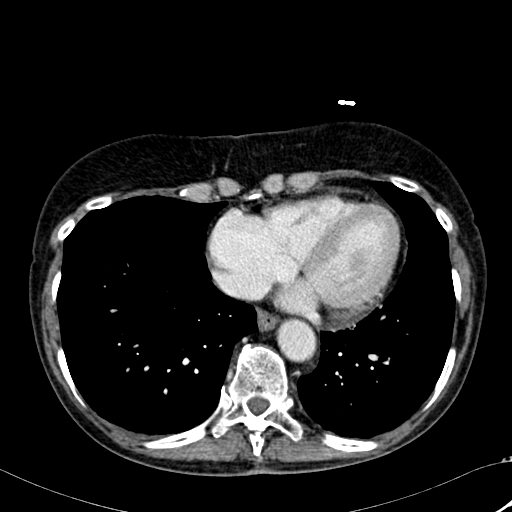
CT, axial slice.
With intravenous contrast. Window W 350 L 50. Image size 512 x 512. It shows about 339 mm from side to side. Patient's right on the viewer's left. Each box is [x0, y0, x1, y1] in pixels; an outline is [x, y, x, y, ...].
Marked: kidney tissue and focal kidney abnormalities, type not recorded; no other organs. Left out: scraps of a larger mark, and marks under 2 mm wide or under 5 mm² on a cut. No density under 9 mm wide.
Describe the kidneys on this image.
This slice is about 6 cm above the level of the kidney and shows no kidney.